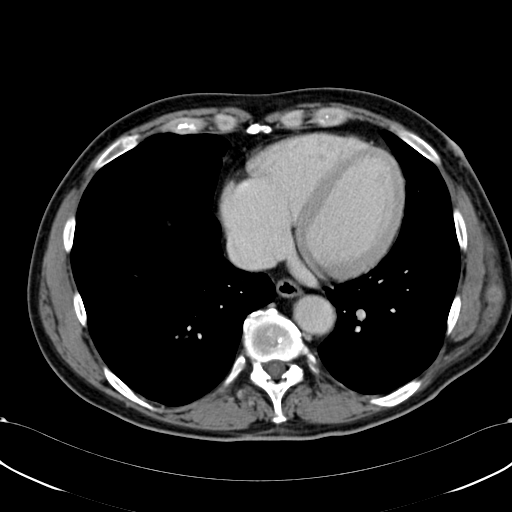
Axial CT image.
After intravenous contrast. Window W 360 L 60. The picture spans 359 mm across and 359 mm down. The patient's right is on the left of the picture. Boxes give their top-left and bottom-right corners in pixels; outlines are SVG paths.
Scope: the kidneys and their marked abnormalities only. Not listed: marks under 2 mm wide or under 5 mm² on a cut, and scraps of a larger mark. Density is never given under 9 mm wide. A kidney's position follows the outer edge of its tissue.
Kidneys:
This slice is about 9 cm above the level of the kidneys and shows no kidney.